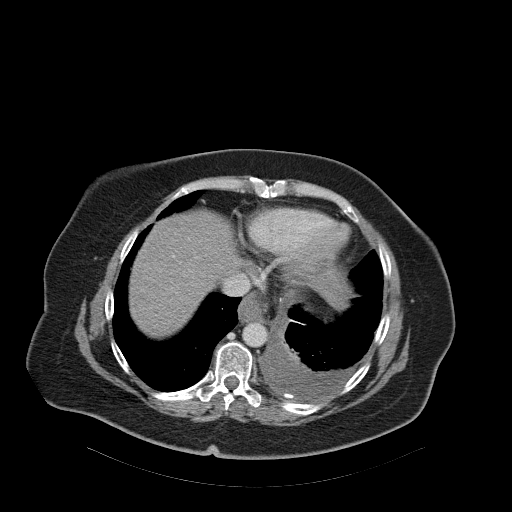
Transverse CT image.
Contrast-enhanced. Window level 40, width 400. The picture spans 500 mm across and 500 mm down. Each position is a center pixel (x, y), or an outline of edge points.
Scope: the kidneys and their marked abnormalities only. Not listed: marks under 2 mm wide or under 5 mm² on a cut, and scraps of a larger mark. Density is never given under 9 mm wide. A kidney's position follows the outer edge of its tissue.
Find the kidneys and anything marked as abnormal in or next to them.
No kidney is on this slice, which lies roughly 7 cm above the level of the kidneys.